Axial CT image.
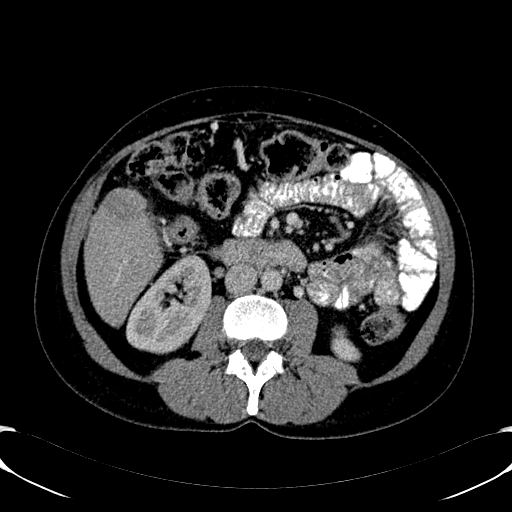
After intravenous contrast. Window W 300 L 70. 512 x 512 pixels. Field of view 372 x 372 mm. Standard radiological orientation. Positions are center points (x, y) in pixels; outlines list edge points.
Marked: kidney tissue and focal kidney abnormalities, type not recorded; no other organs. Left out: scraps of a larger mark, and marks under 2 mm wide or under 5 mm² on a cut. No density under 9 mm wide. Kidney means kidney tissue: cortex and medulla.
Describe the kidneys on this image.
Right kidney tissue: outline (196, 256) (203, 259) (206, 263) (211, 276) (211, 301) (208, 310) (195, 333) (179, 349) (167, 354) (157, 354) (134, 348) (126, 338) (126, 326) (131, 311) (134, 309) (140, 298) (167, 270) (183, 259). Left kidney tissue: outline (335, 326) (345, 326) (347, 327) (348, 329) (348, 337) (347, 338) (361, 353) (361, 359) (358, 362) (354, 363) (346, 362) (338, 358) (334, 354) (332, 349) (332, 338) (334, 336) (332, 333) (332, 328), at the level of its lower third.
No focal abnormality is marked in either kidney on this image.